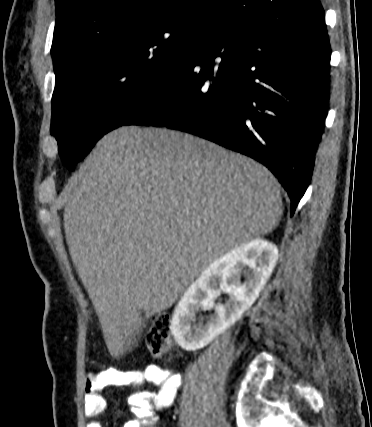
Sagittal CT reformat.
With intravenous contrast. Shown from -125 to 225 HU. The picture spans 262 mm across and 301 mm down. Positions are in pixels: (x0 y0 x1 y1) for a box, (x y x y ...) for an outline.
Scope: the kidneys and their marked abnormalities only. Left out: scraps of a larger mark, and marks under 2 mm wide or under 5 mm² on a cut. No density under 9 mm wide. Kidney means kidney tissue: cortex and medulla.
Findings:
Right kidney (169 238 280 353).
No lesion is recorded in the right kidney on this cut.